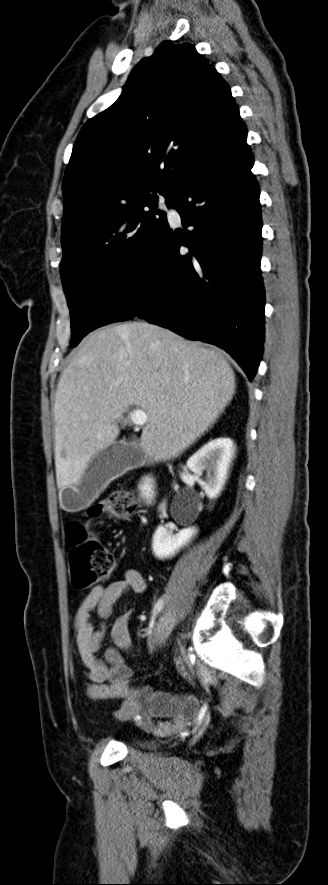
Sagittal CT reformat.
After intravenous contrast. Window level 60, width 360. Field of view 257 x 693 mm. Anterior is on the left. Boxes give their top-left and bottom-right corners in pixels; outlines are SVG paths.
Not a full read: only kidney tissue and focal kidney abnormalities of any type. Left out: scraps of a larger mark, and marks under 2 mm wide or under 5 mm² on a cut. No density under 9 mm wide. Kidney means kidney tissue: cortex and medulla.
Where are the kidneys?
Right kidney tissue: in two parts, outline M163 524L173 534L178 533L186 528L194 527L196 530V536L174 555L167 558H159L152 551V542L156 531L159 526Z and outline M220 437L231 439L233 442L232 455L229 461L228 468V478L217 495L214 498L209 499L204 489L206 481L209 479L208 475L204 471L201 474H196L189 468L188 460L208 443Z.
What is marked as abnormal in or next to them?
No lesion is recorded in the right kidney on this cut.